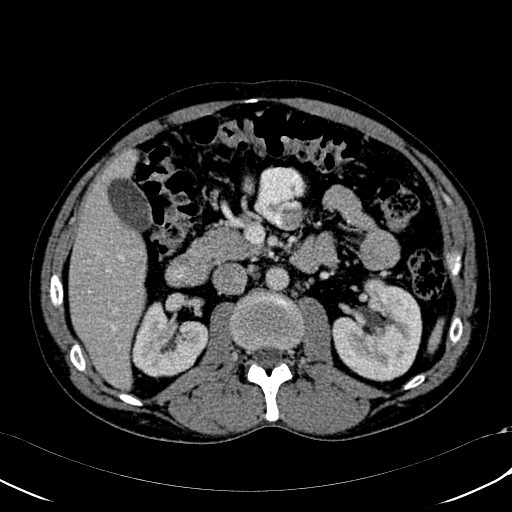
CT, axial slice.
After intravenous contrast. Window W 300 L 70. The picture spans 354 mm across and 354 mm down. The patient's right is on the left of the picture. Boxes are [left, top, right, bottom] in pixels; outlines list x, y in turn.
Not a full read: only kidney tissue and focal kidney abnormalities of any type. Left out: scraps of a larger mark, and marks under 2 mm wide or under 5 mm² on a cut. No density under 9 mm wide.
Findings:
Right kidney [132, 301, 210, 379]. Left kidney tissue: [330, 277, 424, 383], cut through its mid portion.
No focal abnormality is recorded in either kidney on this cut.